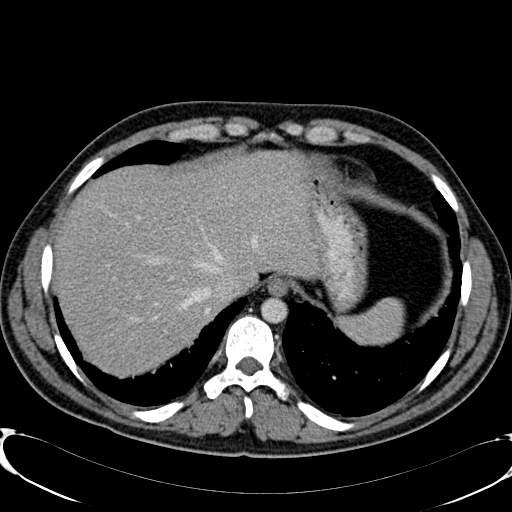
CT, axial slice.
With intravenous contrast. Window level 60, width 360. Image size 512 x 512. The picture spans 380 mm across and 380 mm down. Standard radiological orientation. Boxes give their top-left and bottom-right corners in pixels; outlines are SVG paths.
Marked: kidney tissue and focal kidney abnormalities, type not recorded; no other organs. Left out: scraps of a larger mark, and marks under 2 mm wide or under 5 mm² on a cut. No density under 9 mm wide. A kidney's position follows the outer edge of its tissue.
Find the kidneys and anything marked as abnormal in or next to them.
No kidney is on this slice, which lies roughly 4 cm above the level of the kidneys.